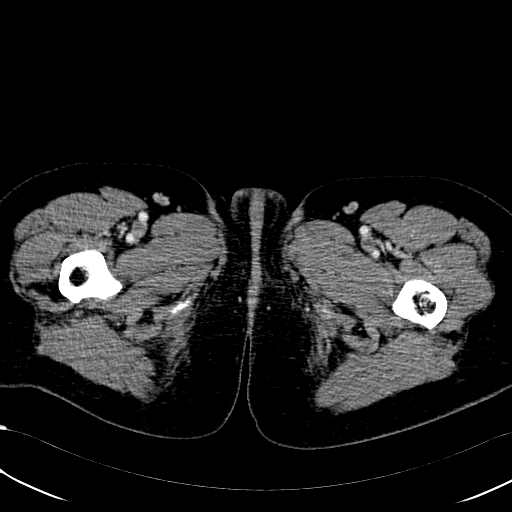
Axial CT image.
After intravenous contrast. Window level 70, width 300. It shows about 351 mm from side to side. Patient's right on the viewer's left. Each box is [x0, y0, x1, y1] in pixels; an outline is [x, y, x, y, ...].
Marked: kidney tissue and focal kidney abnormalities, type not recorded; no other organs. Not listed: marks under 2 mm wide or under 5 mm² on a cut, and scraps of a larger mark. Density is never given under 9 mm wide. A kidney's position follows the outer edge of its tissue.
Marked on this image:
No kidney is on this slice, which lies roughly 24 cm below the level of the kidneys.